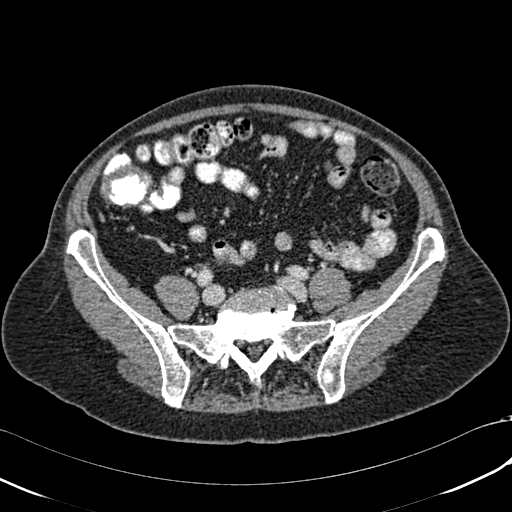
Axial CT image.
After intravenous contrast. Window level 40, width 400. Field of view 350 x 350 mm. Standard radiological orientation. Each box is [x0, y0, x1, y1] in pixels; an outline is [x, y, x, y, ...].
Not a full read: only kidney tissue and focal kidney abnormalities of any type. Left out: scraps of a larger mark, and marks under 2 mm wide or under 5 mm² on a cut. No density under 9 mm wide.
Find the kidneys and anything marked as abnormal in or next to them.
No kidney is on this slice, which lies roughly 5 cm below the level of the kidneys.